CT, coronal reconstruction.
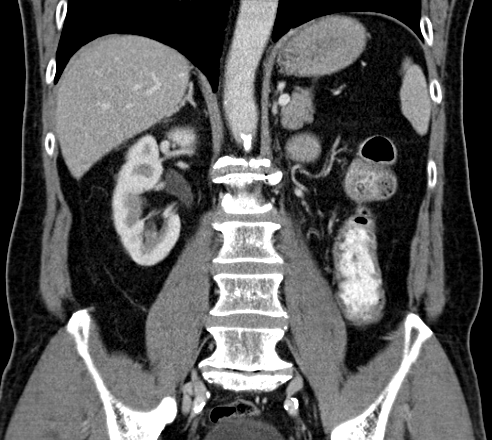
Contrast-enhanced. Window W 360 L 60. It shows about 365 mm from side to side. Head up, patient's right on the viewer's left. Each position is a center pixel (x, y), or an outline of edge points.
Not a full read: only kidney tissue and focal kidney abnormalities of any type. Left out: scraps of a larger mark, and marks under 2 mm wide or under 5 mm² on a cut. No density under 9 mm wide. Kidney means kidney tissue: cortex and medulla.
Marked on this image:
Right kidney tissue: in two parts, outline (146, 136) (153, 137) (156, 141) (158, 157) (161, 161) (163, 170) (158, 182) (158, 187) (156, 189) (145, 192) (140, 197) (141, 212) (142, 216) (145, 218) (145, 227) (148, 230) (162, 231) (165, 228) (166, 220) (170, 214) (173, 216) (177, 215) (181, 222) (181, 230) (179, 236) (168, 254) (161, 261) (149, 266) (136, 263) (133, 259) (133, 257) (125, 246) (122, 237) (117, 231) (114, 212) (114, 196) (116, 193) (116, 185) (121, 177) (123, 166) (129, 159) (127, 157) (132, 147) and outline (180, 129) (191, 131) (194, 136) (194, 142) (191, 145) (191, 148) (181, 147) (180, 145) (169, 138) (170, 132) (173, 132). The left renal fossa holds no kidney.
No focal abnormality is marked in the right kidney on this image.